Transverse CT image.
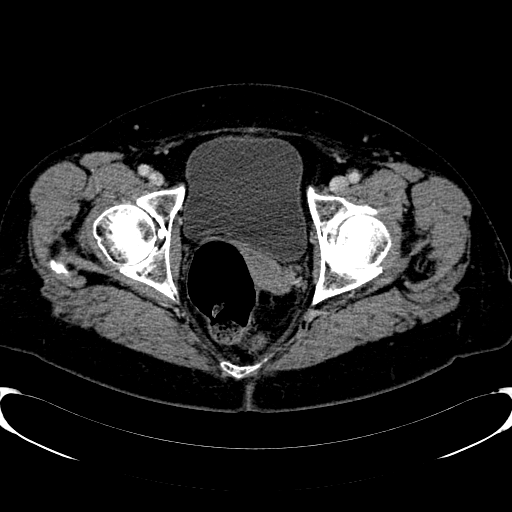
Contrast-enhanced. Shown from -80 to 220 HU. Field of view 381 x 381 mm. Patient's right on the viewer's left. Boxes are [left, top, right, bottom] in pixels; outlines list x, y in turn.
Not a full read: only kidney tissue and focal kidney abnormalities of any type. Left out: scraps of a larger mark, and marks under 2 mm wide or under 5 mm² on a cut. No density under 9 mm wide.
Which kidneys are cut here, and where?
The slice lies below the level of the kidneys, by about 13 cm; no kidney tissue is cut.
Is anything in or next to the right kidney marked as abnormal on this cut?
No.
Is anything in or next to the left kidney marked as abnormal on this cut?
No.